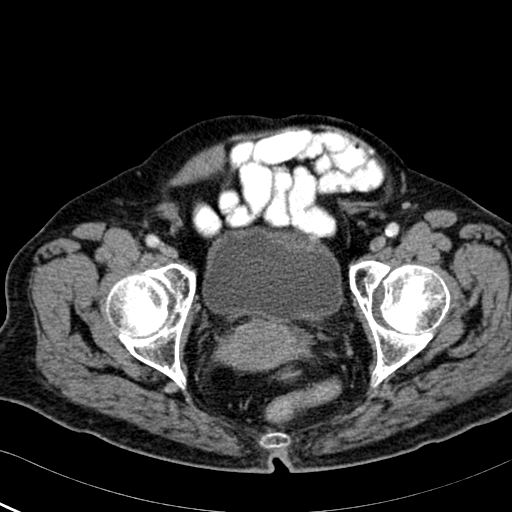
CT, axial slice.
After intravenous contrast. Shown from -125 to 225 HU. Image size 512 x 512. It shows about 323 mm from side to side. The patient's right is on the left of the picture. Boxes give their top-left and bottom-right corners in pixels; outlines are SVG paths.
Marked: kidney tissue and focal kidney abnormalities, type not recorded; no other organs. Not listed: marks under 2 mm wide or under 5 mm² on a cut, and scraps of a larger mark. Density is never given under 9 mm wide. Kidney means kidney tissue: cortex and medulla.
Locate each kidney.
The slice lies below the level of the kidneys, by roughly 15 cm; no kidney tissue is cut.
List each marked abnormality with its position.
None.